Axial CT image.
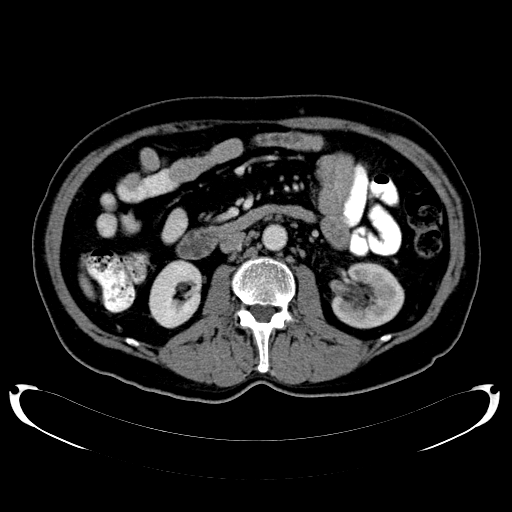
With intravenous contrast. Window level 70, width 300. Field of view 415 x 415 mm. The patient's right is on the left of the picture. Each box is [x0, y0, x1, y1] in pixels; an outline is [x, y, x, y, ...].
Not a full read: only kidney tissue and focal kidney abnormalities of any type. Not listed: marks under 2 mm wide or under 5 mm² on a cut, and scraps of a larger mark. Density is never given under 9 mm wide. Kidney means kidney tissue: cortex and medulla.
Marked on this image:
Right kidney tissue: outline [176, 261, 190, 263, 198, 271, 199, 270, 202, 276, 201, 300, 198, 309, 196, 307, 189, 319, 180, 323, 182, 325, 167, 328, 161, 325, 162, 324, 158, 322, 151, 313, 151, 292, 153, 285, 160, 273, 167, 266]. Left kidney tissue: outline [357, 263, 376, 263, 384, 266, 395, 276, 402, 286, 403, 290, 405, 291, 405, 302, 403, 303, 401, 310, 391, 321, 382, 324, 381, 326, 371, 328, 353, 327, 339, 320, 333, 311, 332, 301, 334, 297, 337, 295, 342, 296, 346, 301, 354, 303, 355, 306, 365, 307, 373, 302, 374, 296, 371, 288, 362, 283, 354, 283, 350, 279, 348, 269, 350, 266].
| Finding and side | Description | Size on this cut | Attenuation | Position |
|---|---|---|---|---|
| lesion in the left renal pelvis | - | 11 mm | about 70 HU inside | [332, 278, 346, 294] |
No focal abnormality is marked in the right kidney on this image.